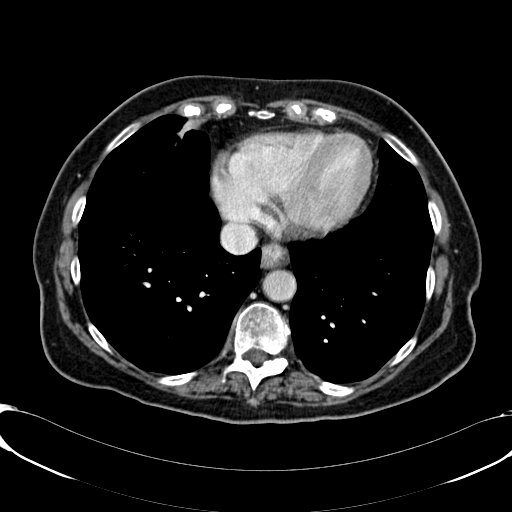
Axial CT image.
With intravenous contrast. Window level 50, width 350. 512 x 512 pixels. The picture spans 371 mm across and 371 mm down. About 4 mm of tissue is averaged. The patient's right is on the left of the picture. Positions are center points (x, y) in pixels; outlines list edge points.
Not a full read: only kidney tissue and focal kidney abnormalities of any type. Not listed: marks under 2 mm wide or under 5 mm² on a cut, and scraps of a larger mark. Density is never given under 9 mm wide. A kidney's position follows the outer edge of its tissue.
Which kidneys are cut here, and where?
This slice is about 4 cm above the level of the kidneys and shows no kidney.
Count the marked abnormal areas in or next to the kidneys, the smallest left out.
None.